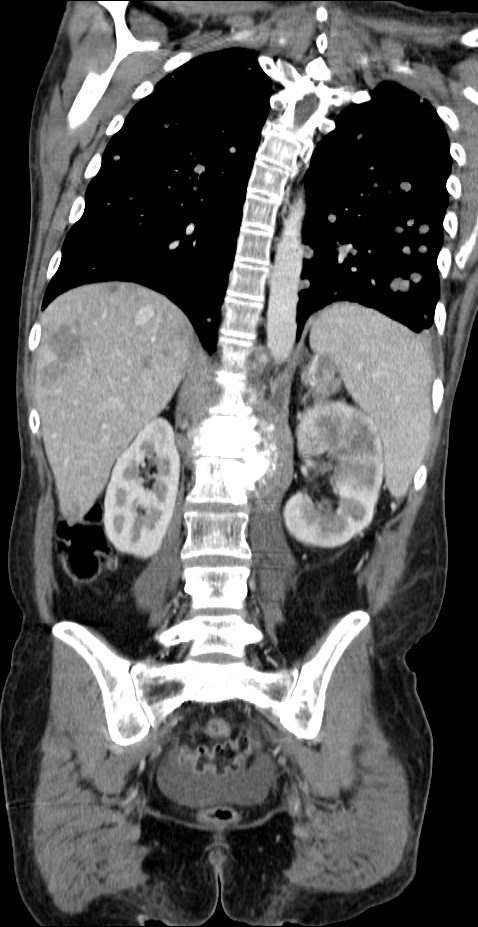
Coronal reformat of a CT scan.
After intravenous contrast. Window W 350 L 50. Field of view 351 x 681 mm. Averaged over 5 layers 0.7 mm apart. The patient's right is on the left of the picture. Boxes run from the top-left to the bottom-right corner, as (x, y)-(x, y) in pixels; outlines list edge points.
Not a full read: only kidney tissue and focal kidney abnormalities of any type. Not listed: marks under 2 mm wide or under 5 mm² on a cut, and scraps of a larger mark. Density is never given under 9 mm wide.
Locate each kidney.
The right renal parenchyma is at (102, 416)-(182, 561). Left kidney tissue: (282, 401)-(385, 549).
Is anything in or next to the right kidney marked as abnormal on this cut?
No. The right kidney shows no marked lesion here.
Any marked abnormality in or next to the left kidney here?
No. The left kidney shows no marked lesion here.